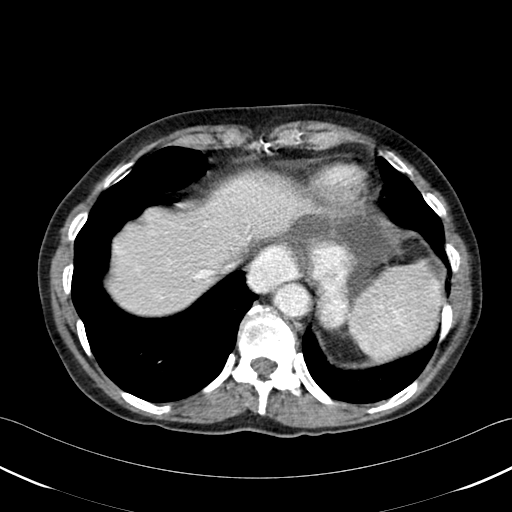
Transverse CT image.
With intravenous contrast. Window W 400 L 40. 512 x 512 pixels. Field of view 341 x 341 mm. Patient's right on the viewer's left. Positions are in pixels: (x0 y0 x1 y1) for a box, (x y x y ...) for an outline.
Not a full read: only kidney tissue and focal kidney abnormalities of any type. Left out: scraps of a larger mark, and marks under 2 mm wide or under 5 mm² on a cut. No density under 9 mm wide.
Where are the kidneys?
The slice lies above the level of the kidneys, by roughly 3 cm; no kidney tissue is cut.
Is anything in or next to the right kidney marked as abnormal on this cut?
No.
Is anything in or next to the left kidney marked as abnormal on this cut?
No.